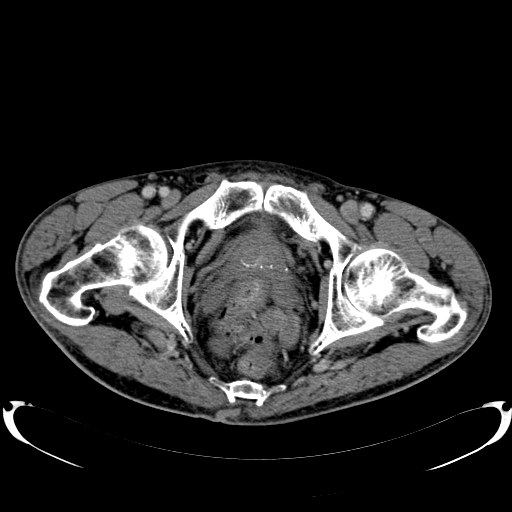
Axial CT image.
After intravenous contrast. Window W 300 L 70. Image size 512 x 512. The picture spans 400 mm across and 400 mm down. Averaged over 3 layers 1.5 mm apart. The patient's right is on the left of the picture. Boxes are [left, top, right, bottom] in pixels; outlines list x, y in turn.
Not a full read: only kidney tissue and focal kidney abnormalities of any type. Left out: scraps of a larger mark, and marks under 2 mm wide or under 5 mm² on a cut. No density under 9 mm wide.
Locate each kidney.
This slice is roughly 15 cm below the level of the kidneys and shows no kidney.
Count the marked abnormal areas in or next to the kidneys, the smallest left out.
None.